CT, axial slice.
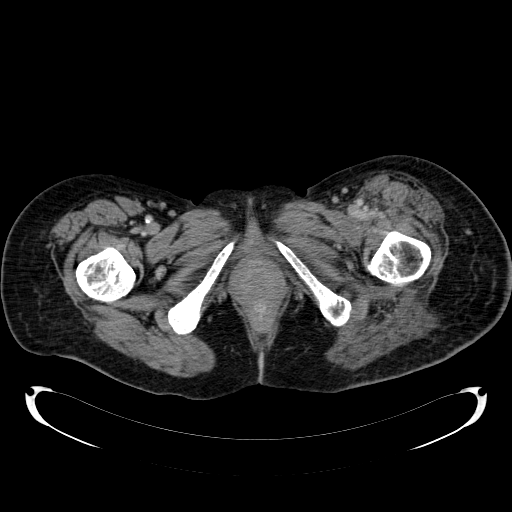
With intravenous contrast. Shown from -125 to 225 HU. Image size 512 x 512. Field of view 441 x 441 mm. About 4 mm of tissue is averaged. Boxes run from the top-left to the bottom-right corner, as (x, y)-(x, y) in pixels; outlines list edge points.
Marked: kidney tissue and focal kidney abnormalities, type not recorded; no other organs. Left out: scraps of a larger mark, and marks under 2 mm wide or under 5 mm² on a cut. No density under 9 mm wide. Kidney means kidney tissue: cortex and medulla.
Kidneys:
This slice is about 17 cm below the level of the kidneys and shows no kidney.